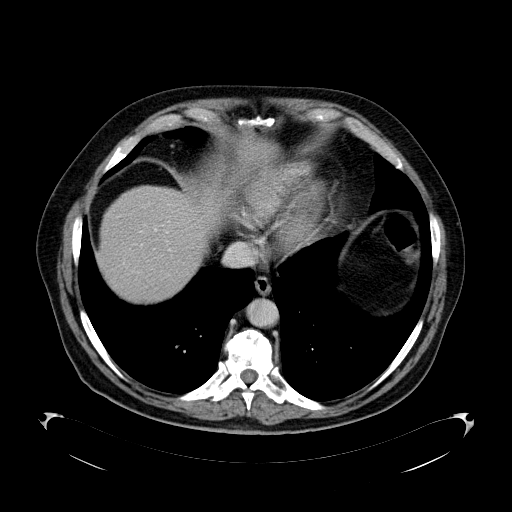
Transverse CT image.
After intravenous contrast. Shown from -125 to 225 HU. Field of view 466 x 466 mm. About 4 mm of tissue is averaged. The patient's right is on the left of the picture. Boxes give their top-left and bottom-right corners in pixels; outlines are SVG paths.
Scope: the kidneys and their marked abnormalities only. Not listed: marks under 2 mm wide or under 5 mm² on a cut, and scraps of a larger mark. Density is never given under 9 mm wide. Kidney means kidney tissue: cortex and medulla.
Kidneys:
No kidney is on this slice, which lies roughly 10 cm above the level of the kidneys.